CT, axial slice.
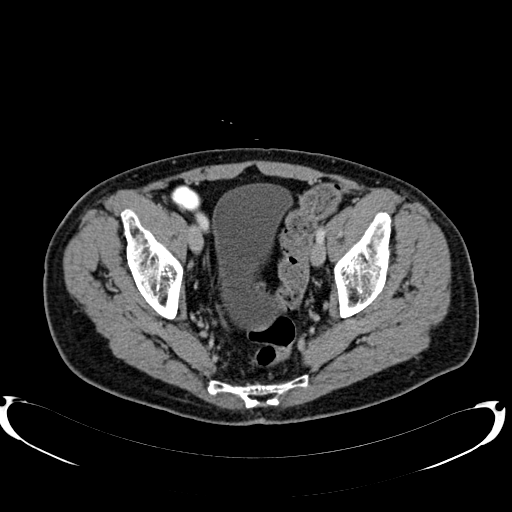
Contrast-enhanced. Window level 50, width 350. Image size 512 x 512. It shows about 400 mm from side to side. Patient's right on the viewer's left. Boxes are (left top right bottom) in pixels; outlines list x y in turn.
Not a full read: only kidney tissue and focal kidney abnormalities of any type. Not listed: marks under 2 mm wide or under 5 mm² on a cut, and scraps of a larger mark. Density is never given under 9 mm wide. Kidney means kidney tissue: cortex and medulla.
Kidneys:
This slice is roughly 13 cm below the level of the kidneys and shows no kidney.